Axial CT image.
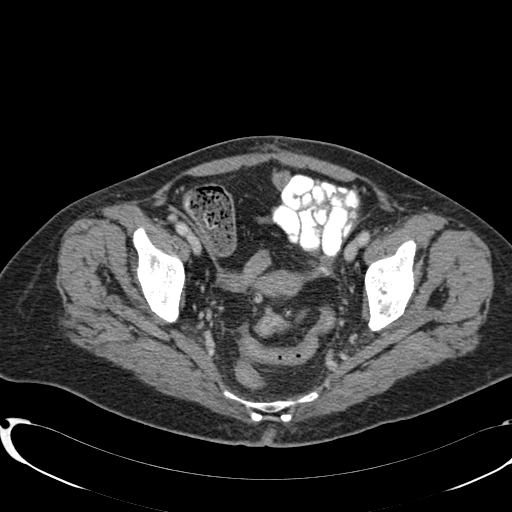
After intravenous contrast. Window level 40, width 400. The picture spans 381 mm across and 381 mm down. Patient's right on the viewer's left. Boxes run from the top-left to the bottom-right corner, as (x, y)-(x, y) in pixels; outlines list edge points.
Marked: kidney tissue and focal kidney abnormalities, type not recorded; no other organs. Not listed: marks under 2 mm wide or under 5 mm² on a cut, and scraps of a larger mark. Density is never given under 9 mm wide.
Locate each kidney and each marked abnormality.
No kidney is on this slice, which lies about 12 cm below the level of the kidneys.